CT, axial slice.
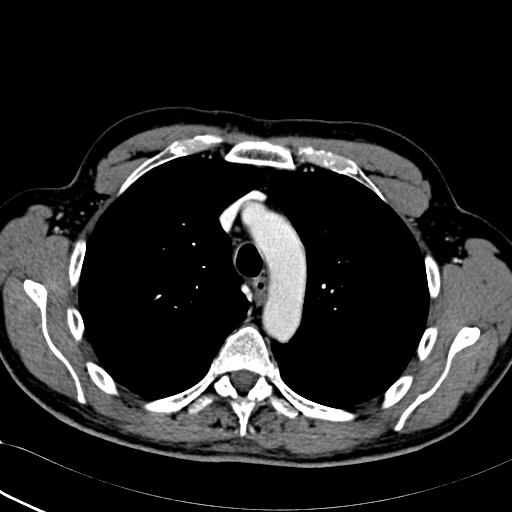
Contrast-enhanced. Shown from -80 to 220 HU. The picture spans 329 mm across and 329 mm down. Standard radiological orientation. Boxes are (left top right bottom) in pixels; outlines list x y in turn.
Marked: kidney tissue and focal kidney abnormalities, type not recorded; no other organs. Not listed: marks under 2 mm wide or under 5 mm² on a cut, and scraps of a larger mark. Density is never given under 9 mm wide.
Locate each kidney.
This slice is roughly 20 cm above the level of the kidney and shows no kidney.
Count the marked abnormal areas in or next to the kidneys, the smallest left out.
None.